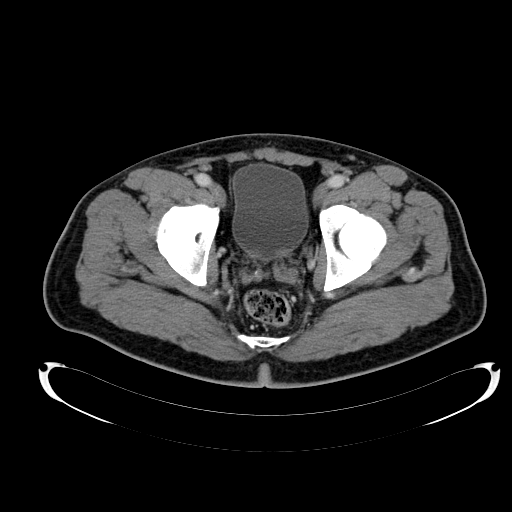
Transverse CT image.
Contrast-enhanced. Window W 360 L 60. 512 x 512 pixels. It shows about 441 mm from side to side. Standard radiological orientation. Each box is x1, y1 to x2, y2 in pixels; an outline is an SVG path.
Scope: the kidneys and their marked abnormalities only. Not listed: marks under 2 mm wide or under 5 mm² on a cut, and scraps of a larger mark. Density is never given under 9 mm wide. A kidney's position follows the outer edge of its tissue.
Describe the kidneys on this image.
The slice lies below the level of the kidneys, by roughly 15 cm; no kidney tissue is cut.